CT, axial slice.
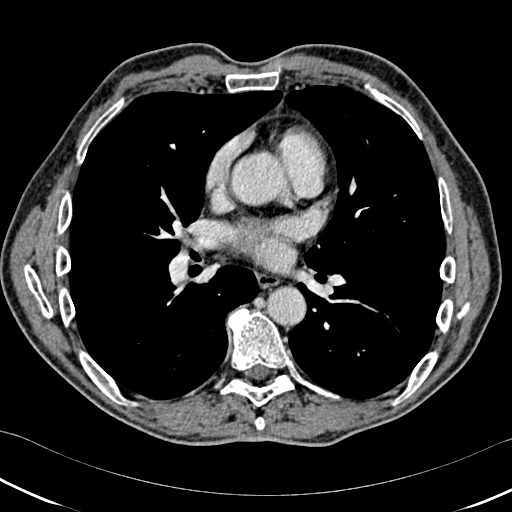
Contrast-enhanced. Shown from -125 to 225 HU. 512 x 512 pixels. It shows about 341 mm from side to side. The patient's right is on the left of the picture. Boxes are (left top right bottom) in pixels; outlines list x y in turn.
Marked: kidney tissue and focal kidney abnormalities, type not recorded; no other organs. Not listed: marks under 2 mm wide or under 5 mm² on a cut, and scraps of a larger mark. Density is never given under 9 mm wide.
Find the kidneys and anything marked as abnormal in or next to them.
No kidney is on this slice, which lies roughly 11 cm above the level of the kidneys.